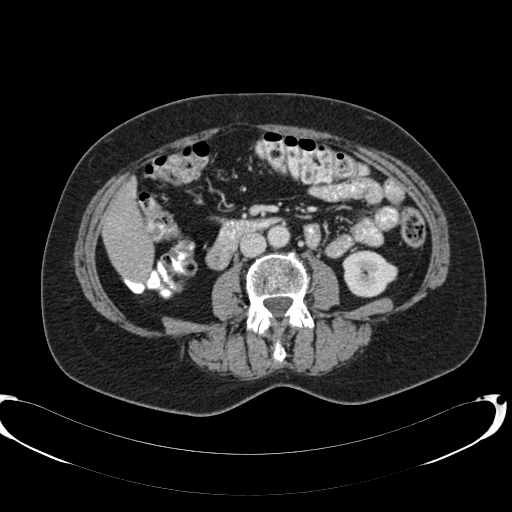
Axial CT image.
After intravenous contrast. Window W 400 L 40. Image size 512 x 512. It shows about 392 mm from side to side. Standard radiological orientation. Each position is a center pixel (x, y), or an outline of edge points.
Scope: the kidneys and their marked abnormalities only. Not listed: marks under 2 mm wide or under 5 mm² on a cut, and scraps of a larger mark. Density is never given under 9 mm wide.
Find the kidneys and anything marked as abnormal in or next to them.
Right kidney tissue: center (180, 283). Left kidney tissue: outline (358, 251) (371, 251) (377, 253) (386, 261) (396, 266) (397, 268) (397, 277) (389, 284) (387, 289) (380, 295) (359, 296) (354, 294) (347, 286) (344, 276) (344, 261) (347, 256) (352, 255) (353, 253) (356, 253), cut through its lower third.
No focal abnormality is marked in either kidney on this image.